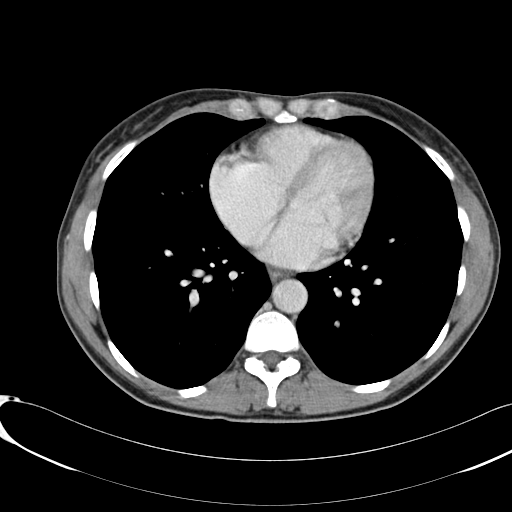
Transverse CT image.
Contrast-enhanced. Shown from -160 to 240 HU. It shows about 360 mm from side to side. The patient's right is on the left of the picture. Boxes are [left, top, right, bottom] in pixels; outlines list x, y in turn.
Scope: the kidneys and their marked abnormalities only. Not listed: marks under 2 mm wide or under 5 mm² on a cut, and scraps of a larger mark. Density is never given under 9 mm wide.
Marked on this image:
This slice is about 6 cm above the level of the kidneys and shows no kidney.